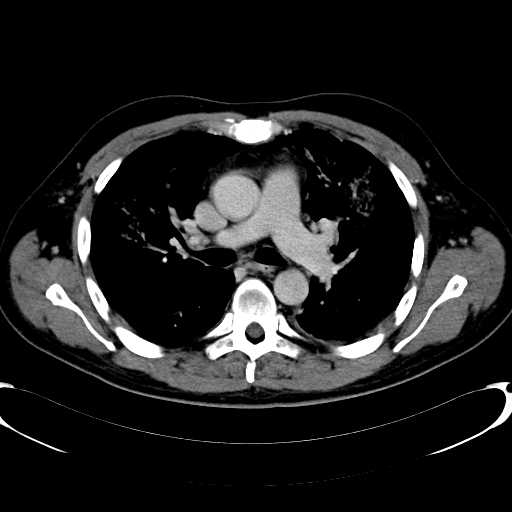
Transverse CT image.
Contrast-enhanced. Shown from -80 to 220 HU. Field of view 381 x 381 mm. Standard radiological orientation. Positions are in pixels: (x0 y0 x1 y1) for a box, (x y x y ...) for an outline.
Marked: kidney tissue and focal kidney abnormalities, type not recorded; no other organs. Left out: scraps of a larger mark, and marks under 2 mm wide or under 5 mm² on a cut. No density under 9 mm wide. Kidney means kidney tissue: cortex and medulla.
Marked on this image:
The slice lies above the level of the kidneys, by about 14 cm; no kidney tissue is cut.